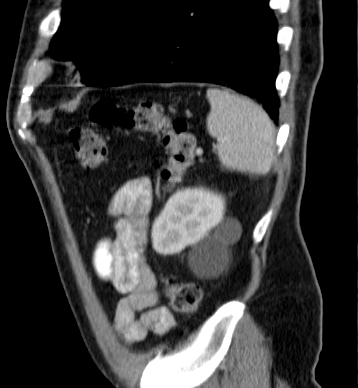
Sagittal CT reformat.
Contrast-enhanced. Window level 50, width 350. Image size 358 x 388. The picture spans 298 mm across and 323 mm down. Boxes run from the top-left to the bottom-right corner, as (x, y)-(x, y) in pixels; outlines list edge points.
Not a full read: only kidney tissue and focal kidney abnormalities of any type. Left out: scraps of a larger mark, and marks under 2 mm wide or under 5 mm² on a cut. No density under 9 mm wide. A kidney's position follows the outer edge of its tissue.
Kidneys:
Left kidney tissue: outline (188, 188) (207, 189) (209, 191) (216, 193) (221, 199) (224, 206) (223, 219) (215, 227) (215, 232) (211, 236) (201, 240) (195, 245) (188, 245) (175, 254) (161, 253) (155, 249) (153, 241) (152, 228) (154, 223) (171, 197) (179, 190).
| Finding and side | Description | Size on this cut | Attenuation | Position |
|---|---|---|---|---|
| abnormality, left kidney | posterior part | 5.8 x 3.5 cm | attenuation near 10 HU, near water density | outline (227, 217) (236, 218) (242, 225) (242, 233) (240, 239) (235, 245) (229, 247) (231, 252) (230, 267) (225, 273) (216, 278) (202, 279) (196, 276) (188, 266) (187, 258) (190, 250) (197, 242) (214, 233) (216, 230) (215, 225) (222, 219) |